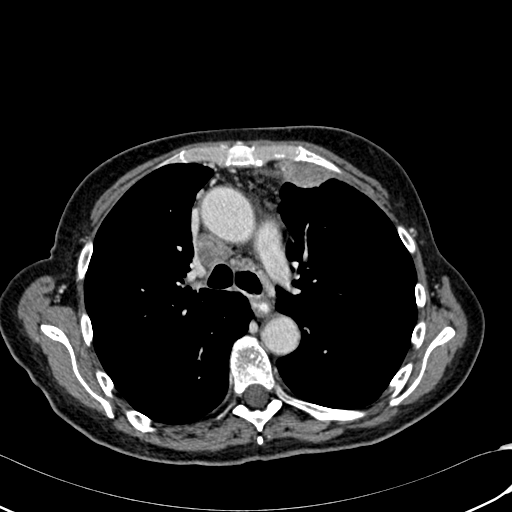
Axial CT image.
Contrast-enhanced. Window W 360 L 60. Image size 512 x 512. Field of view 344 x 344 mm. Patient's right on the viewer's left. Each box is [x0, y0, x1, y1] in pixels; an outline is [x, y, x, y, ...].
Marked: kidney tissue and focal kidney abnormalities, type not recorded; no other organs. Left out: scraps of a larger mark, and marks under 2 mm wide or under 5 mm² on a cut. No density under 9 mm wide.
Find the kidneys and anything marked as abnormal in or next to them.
This slice is roughly 15 cm above the level of the kidneys and shows no kidney.